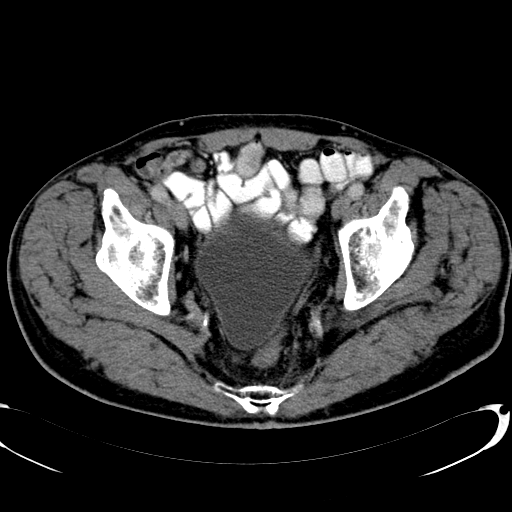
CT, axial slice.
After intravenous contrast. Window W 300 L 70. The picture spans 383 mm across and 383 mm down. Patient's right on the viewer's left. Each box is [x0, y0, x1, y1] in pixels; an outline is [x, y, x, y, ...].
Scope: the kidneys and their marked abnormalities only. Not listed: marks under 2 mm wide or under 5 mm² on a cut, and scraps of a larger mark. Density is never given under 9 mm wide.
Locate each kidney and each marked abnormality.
The slice lies below the level of the kidneys, by roughly 7 cm; no kidney tissue is cut.